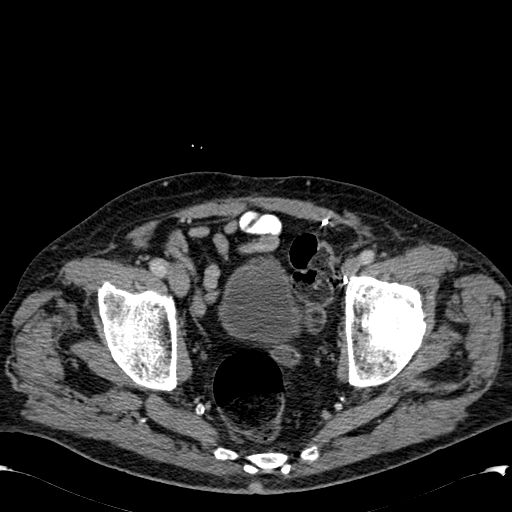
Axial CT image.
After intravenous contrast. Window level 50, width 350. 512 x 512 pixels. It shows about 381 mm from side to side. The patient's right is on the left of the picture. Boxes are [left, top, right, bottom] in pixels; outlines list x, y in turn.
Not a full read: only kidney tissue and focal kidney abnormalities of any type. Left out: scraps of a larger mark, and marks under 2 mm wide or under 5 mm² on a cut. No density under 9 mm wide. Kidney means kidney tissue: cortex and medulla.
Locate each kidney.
This slice is about 15 cm below the level of the kidneys and shows no kidney.
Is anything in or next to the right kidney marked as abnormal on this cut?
No.
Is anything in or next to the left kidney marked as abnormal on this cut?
No.